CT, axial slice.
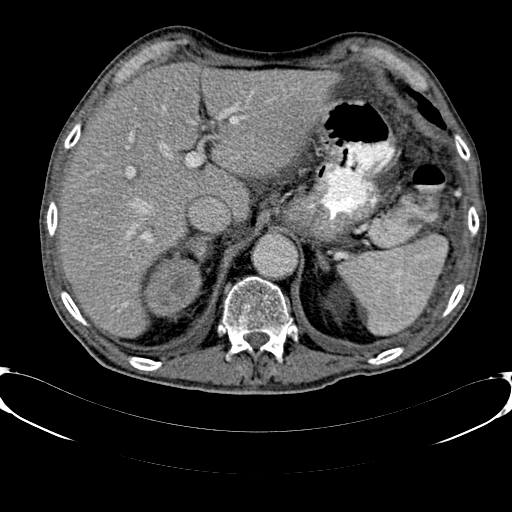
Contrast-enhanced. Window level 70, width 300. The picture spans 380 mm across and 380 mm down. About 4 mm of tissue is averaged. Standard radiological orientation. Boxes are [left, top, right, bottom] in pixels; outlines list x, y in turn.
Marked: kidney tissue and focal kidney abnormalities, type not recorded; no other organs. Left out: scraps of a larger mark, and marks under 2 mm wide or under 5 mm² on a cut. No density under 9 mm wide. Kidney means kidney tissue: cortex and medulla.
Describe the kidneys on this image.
Right kidney tissue: outline [175, 255, 181, 256, 182, 259, 189, 261, 195, 266, 201, 274, 201, 284, 197, 295, 187, 306, 173, 314, 159, 314, 148, 306, 146, 299, 147, 286, 150, 282, 152, 274, 154, 273, 158, 265, 161, 264, 164, 260, 170, 259]. No left kidney tissue is outlined on this cut, only the focal lesion.
| Finding | Site and notes | Size | Density | Location |
|---|---|---|---|---|
| focal lesion, left kidney | - | 20 x 20 mm | mean about 5 HU, near water density | [326, 283, 353, 310] |
No focal lesion is recorded in the right kidney on this cut.